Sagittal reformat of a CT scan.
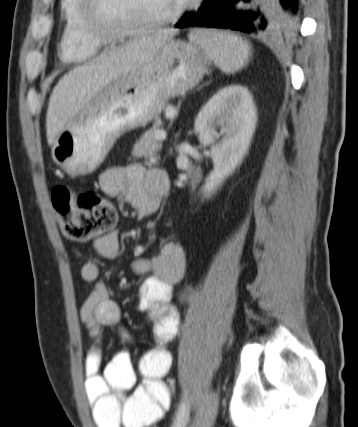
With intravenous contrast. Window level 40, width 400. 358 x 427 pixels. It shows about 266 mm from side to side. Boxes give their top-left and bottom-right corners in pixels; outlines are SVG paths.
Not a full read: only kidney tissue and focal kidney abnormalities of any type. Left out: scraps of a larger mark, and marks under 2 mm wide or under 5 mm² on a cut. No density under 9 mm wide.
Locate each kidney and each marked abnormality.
The left renal parenchyma is at x1=193 y1=83 x2=259 y2=201.
No focal abnormality is marked in the left kidney on this image.